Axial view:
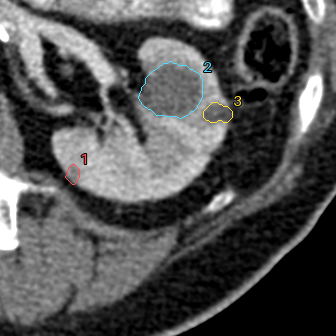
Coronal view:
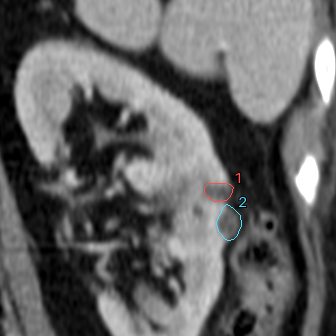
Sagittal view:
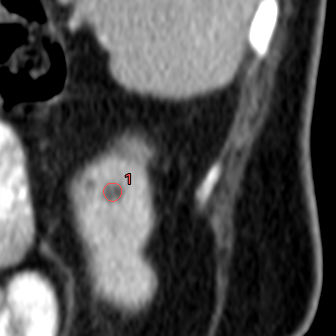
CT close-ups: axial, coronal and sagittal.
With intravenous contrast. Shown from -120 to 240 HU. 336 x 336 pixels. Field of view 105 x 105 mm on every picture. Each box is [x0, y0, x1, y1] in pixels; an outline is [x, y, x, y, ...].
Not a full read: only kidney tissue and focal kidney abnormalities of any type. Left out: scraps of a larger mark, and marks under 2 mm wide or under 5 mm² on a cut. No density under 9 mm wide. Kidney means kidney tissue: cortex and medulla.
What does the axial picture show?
Left kidney tissue: outline [152, 39, 176, 39, 190, 46, 194, 52, 203, 55, 205, 63, 216, 72, 218, 85, 222, 87, 222, 93, 226, 104, 224, 107, 213, 104, 205, 112, 205, 117, 211, 121, 216, 121, 218, 119, 228, 121, 229, 131, 225, 133, 222, 144, 216, 148, 216, 152, 211, 156, 209, 164, 205, 166, 205, 170, 185, 190, 174, 192, 168, 198, 152, 199, 150, 203, 118, 203, 113, 198, 94, 196, 91, 192, 81, 190, 76, 183, 78, 170, 74, 166, 70, 169, 69, 173, 61, 170, 61, 166, 54, 158, 52, 152, 52, 135, 61, 130, 93, 130, 99, 140, 103, 140, 107, 134, 116, 131, 117, 128, 124, 125, 129, 125, 134, 132, 141, 134, 143, 131, 143, 118, 138, 113, 139, 102, 143, 102, 157, 114, 170, 116, 177, 115, 181, 117, 193, 110, 201, 97, 201, 80, 197, 74, 186, 67, 178, 67, 170, 63, 161, 67, 149, 77, 145, 76, 143, 64, 138, 59, 138, 49, 146, 41], cut through its middle third.
1. 5 x 4 mm focal abnormality of the left kidney, medial part.
2. The left kidney has a focal abnormality of 20 x 17 mm, anterior part, about 30 HU inside, darker than the nearby kidney tissue (about 110 HU).
3. Focal abnormality of the left kidney, lateral part, 8 x 6 mm.
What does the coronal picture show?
Left kidney tissue: outline [49, 41, 63, 41, 87, 46, 105, 54, 119, 64, 133, 67, 152, 83, 159, 85, 168, 93, 175, 96, 197, 116, 209, 134, 212, 149, 228, 176, 228, 184, 210, 185, 206, 188, 206, 192, 213, 199, 227, 201, 218, 222, 220, 231, 225, 238, 225, 245, 222, 254, 222, 289, 199, 335, 112, 335, 107, 329, 106, 322, 100, 314, 98, 305, 99, 292, 101, 290, 109, 289, 115, 291, 121, 300, 133, 308, 137, 305, 139, 295, 143, 291, 148, 291, 159, 300, 169, 304, 176, 299, 182, 282, 182, 274, 179, 265, 171, 259, 163, 241, 167, 226, 162, 219, 161, 207, 163, 204, 173, 205, 180, 203, 188, 188, 184, 182, 169, 186, 159, 193, 157, 203, 152, 203, 144, 195, 132, 188, 132, 182, 137, 171, 149, 154, 145, 142, 145, 121, 139, 114, 126, 112, 121, 104, 112, 103, 103, 94, 96, 92, 80, 96, 75, 101, 71, 116, 66, 123, 65, 131, 61, 138, 59, 155, 50, 162, 43, 162, 33, 155, 16, 108, 16, 80, 26, 56, 35, 46].
1. 8 x 5 mm focal abnormality of the left kidney, lateral middle third.
2. Focal abnormality of the left kidney, lateral part, 10 x 7 mm.
Marked but not outlined on the picture:
Focal abnormality of the left kidney, outline [182, 181, 186, 182, 188, 185, 188, 193, 182, 203, 169, 206, 159, 202, 158, 197, 159, 191, 161, 191, 168, 185, 173, 185]; seen only at its margin on this cut.
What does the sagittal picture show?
The left renal parenchyma is at [68, 139, 160, 314].
1. The left kidney has a focal abnormality of 5 x 5 mm.
Marked but not outlined on the picture:
Focal abnormality of the left kidney, at [83, 176, 96, 191]; under 5 mm on this cut.
Axial [203, 102, 233, 123], coronal [204, 183, 234, 202] and sagittal [103, 183, 122, 202] show the same focal abnormality: left kidney, lateral middle third, transverse 8 mm, AP 5 mm, craniocaudal 5 mm.